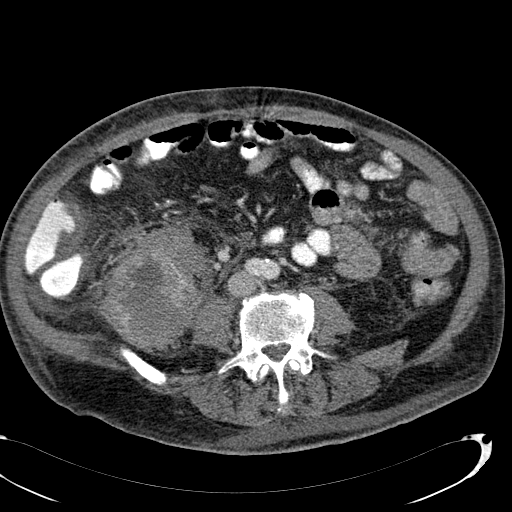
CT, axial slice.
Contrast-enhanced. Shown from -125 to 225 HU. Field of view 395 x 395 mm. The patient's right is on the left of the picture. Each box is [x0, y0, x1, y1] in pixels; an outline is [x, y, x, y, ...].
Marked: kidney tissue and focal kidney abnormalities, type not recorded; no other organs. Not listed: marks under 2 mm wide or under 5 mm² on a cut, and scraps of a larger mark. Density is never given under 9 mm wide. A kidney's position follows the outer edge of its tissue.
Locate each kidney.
No right kidney tissue is outlined on this cut, only the focal abnormality. This cut lies at the very end of the left kidney.
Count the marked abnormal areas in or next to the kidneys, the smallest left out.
One.
- 103 mm focal abnormality of the right kidney, outline [170, 223, 188, 224, 191, 227, 195, 239, 208, 251, 211, 260, 212, 291, 206, 300, 203, 302, 194, 324, 179, 335, 178, 345, 176, 348, 171, 348, 162, 352, 148, 352, 129, 343, 111, 327, 94, 302, 93, 295, 100, 277, 115, 265, 120, 255, 120, 238, 122, 234, 124, 235, 137, 227, 143, 231, 149, 231, 165, 226]; attenuation near 40 HU.